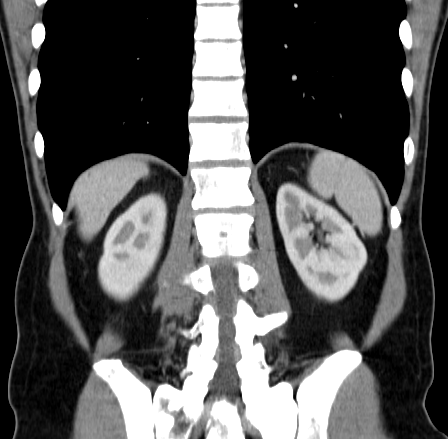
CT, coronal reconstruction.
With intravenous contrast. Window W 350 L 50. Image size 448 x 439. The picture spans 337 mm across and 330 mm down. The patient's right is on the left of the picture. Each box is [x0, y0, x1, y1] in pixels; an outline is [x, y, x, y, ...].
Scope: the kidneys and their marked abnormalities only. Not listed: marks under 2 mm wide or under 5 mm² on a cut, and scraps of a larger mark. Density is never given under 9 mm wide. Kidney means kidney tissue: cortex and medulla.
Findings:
Right kidney tissue: [97, 192, 169, 301]. The left renal parenchyma is at [274, 181, 369, 304].
No abnormality is recorded in either kidney on this cut.